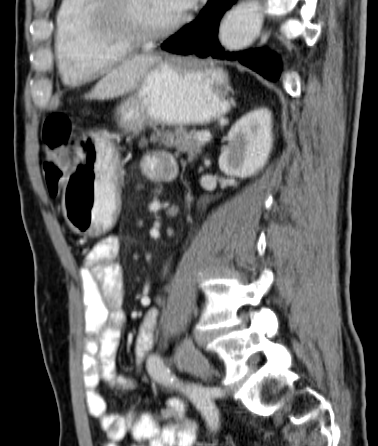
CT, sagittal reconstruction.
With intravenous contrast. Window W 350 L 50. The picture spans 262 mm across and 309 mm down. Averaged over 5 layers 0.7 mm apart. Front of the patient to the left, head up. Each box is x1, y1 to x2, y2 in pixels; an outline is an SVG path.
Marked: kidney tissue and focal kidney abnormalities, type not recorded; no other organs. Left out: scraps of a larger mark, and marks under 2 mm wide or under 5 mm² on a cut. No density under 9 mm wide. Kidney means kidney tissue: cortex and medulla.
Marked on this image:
Left kidney tissue: outline M260 109L268 110L271 119V154L263 167L260 170L254 172L250 176L227 175L221 170L219 163L222 156V152L229 142L227 140L228 134L234 124L240 119L251 112Z.
No focal abnormality is marked in the left kidney on this image.